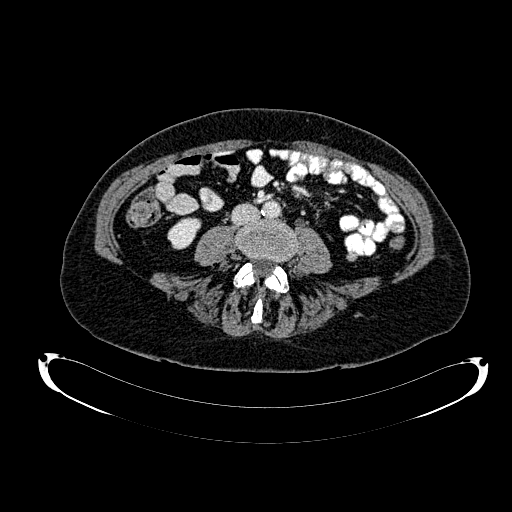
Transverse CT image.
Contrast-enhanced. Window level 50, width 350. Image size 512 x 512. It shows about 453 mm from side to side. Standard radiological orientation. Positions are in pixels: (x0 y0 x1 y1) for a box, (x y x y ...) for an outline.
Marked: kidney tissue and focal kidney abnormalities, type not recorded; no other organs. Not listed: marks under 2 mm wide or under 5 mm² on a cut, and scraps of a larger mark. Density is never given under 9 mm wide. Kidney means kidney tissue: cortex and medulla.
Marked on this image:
The right renal parenchyma is at (166 216 203 251); the slice crosses its lower pole. No left kidney on this image.
No focal abnormality is marked in the right kidney on this image.